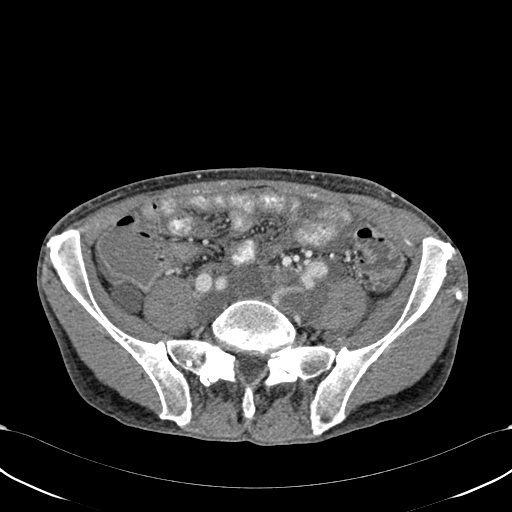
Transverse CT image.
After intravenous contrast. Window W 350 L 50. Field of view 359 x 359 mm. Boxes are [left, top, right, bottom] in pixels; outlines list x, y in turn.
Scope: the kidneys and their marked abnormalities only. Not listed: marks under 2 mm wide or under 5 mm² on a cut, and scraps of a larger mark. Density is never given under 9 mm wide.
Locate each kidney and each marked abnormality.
The slice lies below the level of the kidney, by about 4 cm; no kidney tissue is cut.